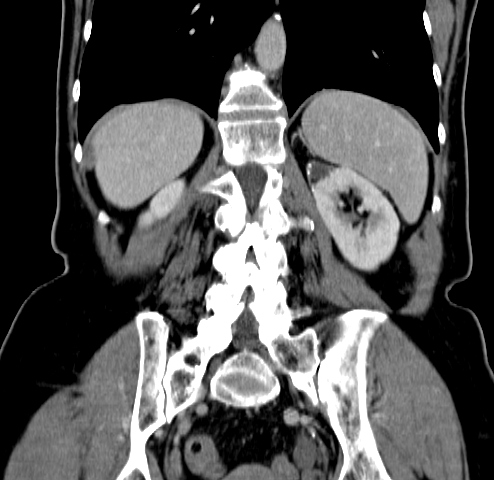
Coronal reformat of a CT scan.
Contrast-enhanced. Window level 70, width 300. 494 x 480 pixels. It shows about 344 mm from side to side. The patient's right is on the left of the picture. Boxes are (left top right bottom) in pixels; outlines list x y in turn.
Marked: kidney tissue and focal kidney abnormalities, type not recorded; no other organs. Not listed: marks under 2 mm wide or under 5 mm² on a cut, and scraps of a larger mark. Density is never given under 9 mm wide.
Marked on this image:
Right kidney tissue: (138 178 186 228). Left kidney tissue: (312 166 401 273).
No focal abnormality is marked in either kidney on this image.